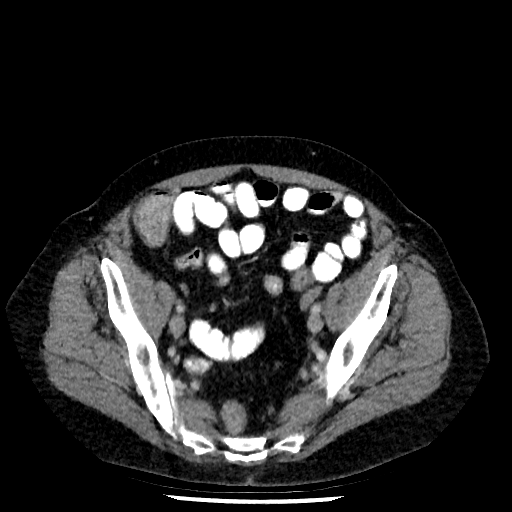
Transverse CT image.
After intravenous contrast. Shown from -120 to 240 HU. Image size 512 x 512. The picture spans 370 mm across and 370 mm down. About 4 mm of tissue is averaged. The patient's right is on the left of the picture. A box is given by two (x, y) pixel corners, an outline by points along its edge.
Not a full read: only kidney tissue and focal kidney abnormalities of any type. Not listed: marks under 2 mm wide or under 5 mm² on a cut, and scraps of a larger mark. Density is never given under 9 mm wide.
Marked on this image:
This slice is roughly 8 cm below the level of the kidneys and shows no kidney.